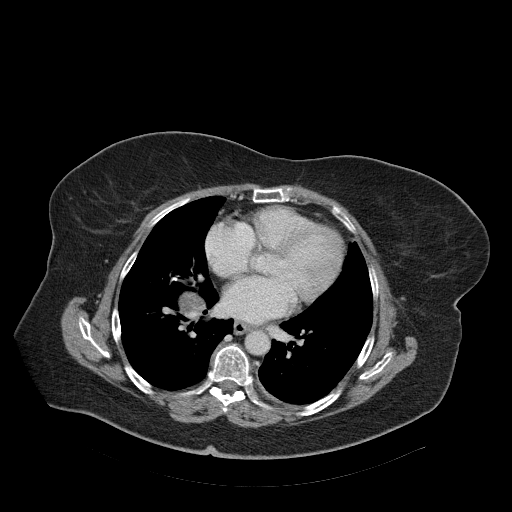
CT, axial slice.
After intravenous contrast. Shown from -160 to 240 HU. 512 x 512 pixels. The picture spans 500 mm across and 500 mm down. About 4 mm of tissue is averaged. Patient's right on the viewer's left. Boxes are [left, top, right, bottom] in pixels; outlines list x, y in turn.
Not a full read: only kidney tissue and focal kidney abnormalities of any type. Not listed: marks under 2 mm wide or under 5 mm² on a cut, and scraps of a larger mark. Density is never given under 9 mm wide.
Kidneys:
This slice is roughly 12 cm above the level of the kidneys and shows no kidney.